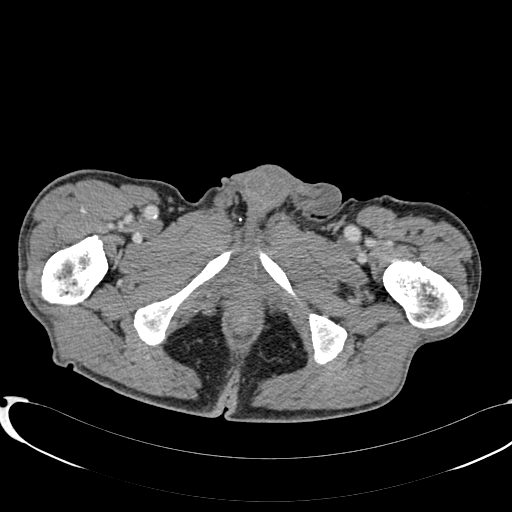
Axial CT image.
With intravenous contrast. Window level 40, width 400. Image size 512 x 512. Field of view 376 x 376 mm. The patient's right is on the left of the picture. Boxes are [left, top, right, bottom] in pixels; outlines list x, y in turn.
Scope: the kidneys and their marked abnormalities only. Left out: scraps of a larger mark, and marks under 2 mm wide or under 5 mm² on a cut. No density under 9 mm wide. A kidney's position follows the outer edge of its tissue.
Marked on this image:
No kidney is on this slice, which lies roughly 23 cm below the level of the kidneys.